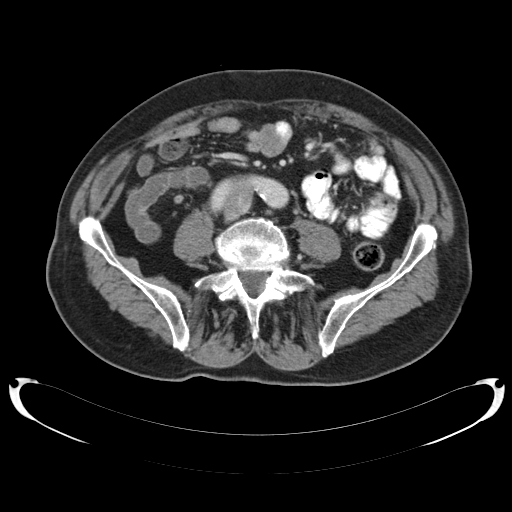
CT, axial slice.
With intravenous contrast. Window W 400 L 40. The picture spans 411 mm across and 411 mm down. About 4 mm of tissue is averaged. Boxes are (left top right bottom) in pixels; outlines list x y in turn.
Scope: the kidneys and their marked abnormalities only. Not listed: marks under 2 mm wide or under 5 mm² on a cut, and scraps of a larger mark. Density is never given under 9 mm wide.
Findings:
This slice is less than 3 cm below the level of the kidneys and shows no kidney.